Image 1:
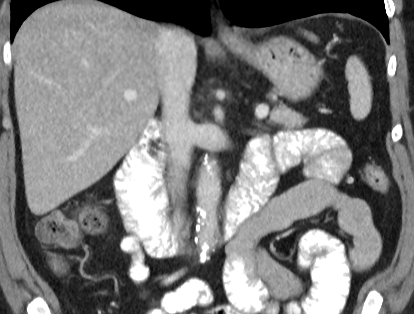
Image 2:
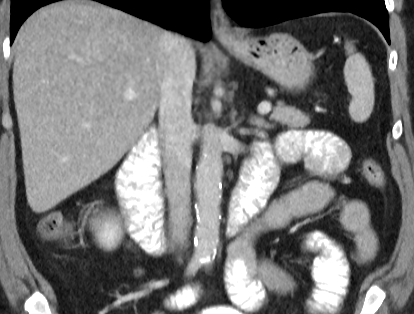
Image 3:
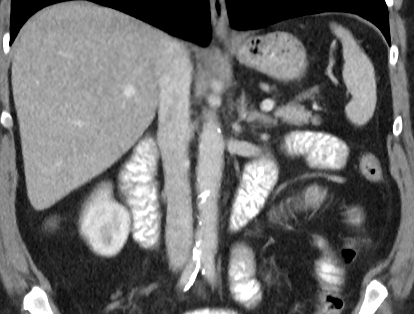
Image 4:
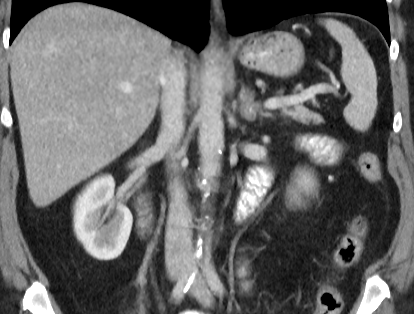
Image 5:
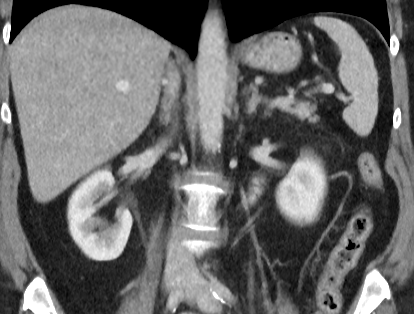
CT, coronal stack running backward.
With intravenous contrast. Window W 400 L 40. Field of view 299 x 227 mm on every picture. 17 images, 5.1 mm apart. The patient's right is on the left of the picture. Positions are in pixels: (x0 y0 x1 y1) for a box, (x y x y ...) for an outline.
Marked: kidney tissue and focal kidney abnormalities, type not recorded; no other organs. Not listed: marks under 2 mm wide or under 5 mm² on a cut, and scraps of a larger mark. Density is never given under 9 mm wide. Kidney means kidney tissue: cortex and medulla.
The right kidney comes into view on image 2. The left kidney comes into view on image 4. Image 3: right kidney (78 183 131 257). Images 1 to 5: no focal lesion recorded.
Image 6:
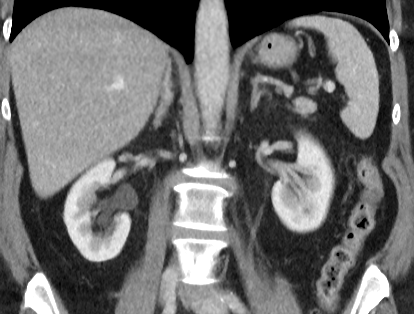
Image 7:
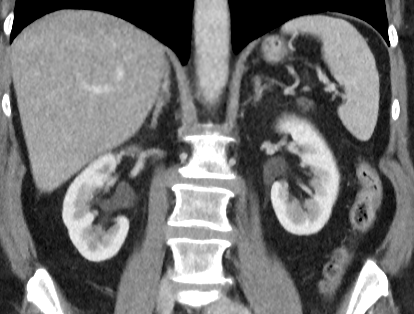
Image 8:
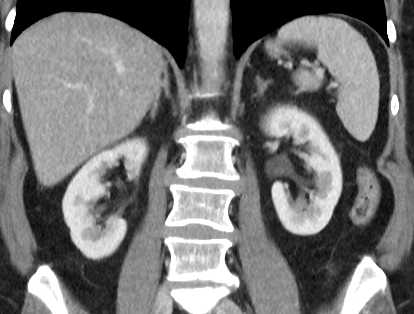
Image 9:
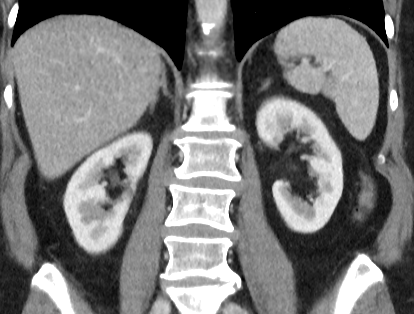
On image 6, right kidney (62 158 132 264) and left kidney (270 133 336 234). Images 6 to 9: no focal lesion recorded.
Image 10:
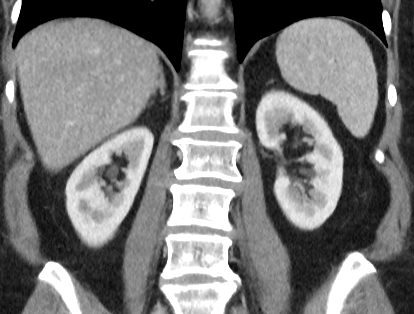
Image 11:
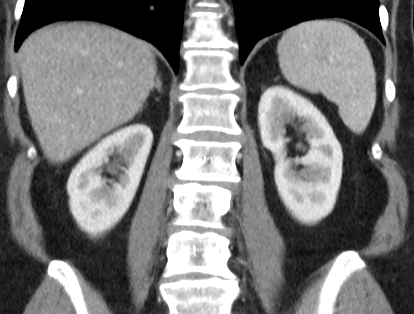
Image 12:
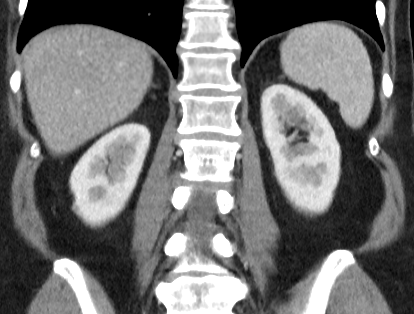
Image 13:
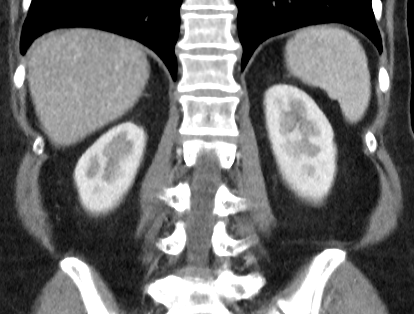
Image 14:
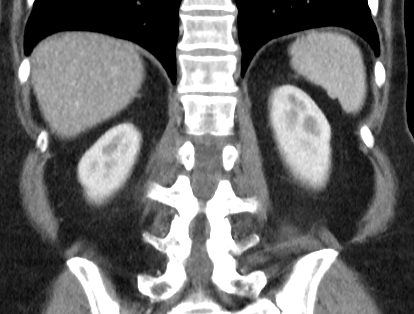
On image 13, right kidney (72 120 147 215) and left kidney (263 82 337 201). Images 10 to 14: no focal lesion recorded.
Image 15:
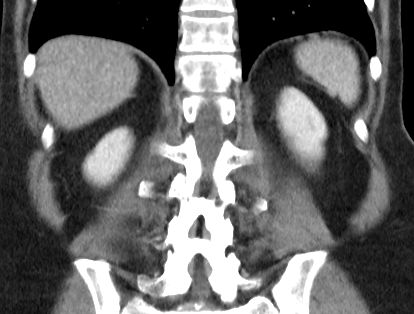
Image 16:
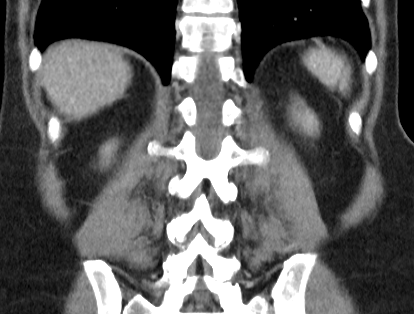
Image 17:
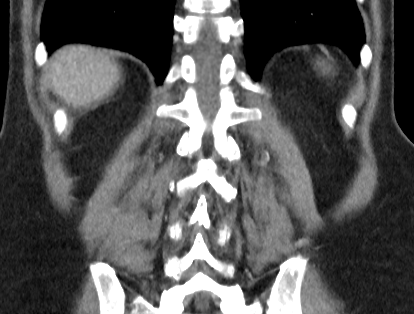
On image 16, left kidney (297 107 319 132). Images 15 to 17: no focal lesion recorded. Right kidney: last seen on image 15. Left kidney: last seen on image 16.
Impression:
Right kidney: about 11.5 cm long, about 130 mL of kidney tissue, no marked focal lesions.
Left kidney: about 11.5 cm long, about 140 mL of kidney tissue, no marked focal lesions.